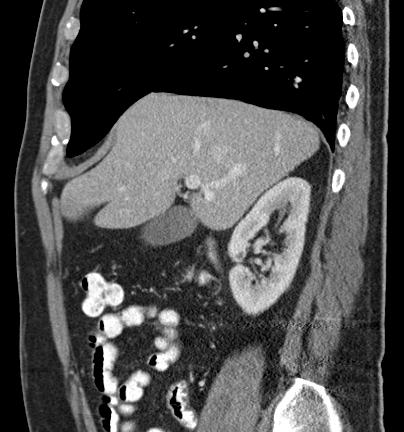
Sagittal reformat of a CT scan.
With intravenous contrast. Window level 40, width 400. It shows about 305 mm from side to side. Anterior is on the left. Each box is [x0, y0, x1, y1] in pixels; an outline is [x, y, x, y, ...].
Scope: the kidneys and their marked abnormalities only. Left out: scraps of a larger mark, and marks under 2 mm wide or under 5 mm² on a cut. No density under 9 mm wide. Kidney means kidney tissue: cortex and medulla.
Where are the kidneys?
Right kidney [226, 175, 313, 317].
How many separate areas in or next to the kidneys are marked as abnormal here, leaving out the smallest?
None.
No focal lesion is recorded in the right kidney on this cut.